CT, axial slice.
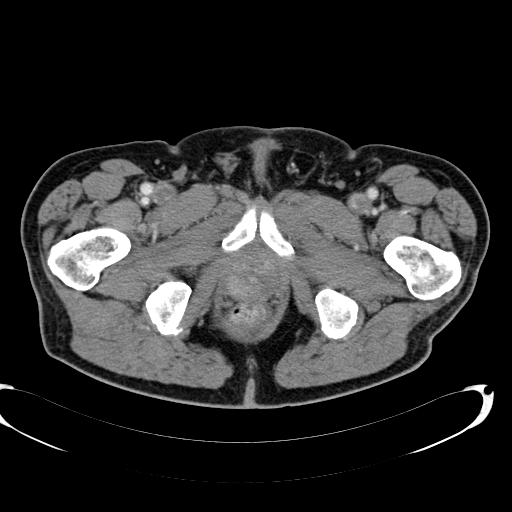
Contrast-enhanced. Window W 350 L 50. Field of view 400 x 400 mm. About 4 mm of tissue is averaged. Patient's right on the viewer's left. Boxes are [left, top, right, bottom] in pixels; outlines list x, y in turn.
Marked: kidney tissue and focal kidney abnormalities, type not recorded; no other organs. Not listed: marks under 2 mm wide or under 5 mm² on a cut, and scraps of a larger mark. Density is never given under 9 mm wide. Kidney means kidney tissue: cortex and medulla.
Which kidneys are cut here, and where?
This slice is about 21 cm below the level of the kidney and shows no kidney.
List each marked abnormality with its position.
None.